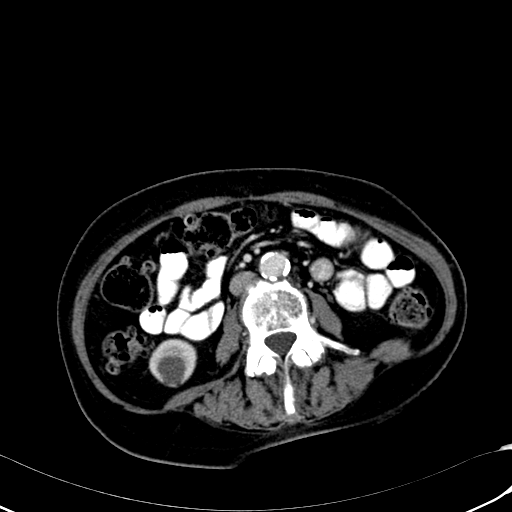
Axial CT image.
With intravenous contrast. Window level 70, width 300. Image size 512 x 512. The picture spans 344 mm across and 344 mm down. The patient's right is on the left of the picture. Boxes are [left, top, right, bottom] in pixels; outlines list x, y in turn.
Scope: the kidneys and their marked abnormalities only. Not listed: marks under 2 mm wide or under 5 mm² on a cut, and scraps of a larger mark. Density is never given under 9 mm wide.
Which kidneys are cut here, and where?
Right kidney tissue: outline [169, 339, 177, 339, 185, 342, 186, 344, 191, 345, 196, 353, 196, 365, 195, 369, 192, 372, 191, 377, 187, 378, 185, 382, 179, 387, 168, 386, 178, 384, 182, 377, 183, 362, 178, 357, 165, 358, 159, 365, 158, 368, 162, 374, 163, 379, 166, 383, 165, 384, 159, 382, 158, 379, 151, 373, 150, 368, 150, 362, 153, 354, 158, 349, 159, 345, 162, 342, 167, 341], cut through its lower third. The left kidney is not seen on this cut.
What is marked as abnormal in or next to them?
- The right kidney has a focal abnormality of 20 mm, at [157, 356, 184, 385]; mean about 20 HU, darker than the nearby kidney tissue (about 120 HU).